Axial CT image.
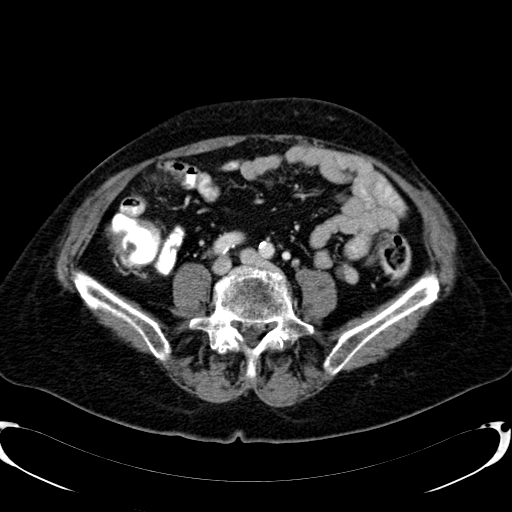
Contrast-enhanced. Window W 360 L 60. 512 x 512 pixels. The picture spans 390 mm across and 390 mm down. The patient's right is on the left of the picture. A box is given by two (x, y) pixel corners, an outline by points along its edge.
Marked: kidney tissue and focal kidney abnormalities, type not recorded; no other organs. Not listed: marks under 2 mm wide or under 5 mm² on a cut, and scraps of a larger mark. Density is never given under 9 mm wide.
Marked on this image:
This slice is roughly 3 cm below the level of the kidney and shows no kidney.